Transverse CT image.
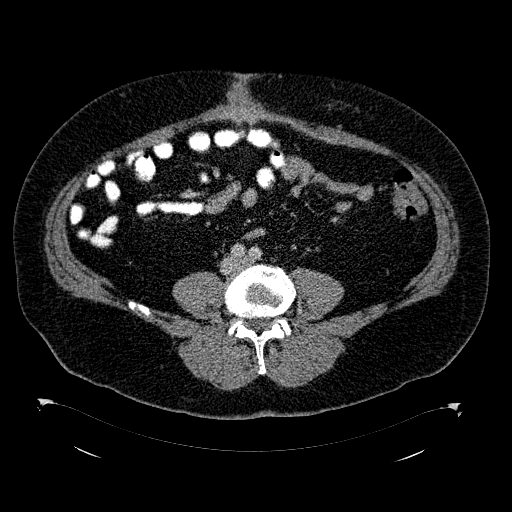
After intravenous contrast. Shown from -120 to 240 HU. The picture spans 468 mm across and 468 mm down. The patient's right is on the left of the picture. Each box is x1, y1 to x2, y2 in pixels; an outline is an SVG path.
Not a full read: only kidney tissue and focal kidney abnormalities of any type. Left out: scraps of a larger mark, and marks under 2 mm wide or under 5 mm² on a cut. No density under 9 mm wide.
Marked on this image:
No kidney is on this slice, which lies about 4 cm below the level of the kidneys.